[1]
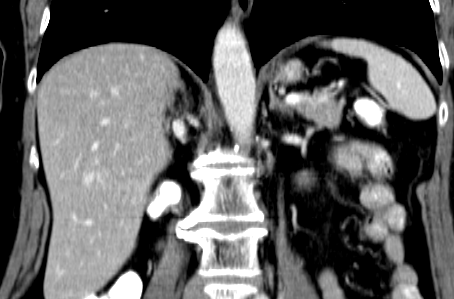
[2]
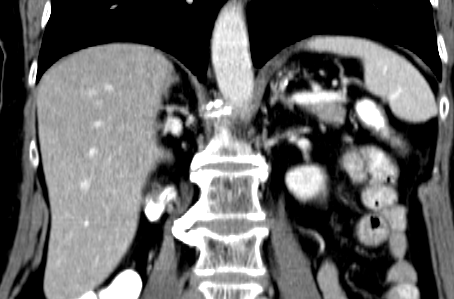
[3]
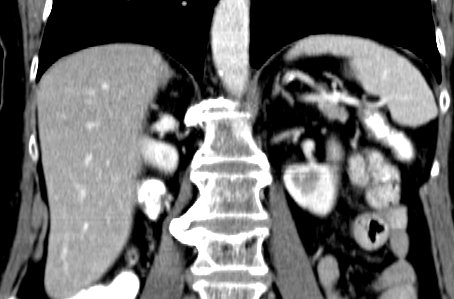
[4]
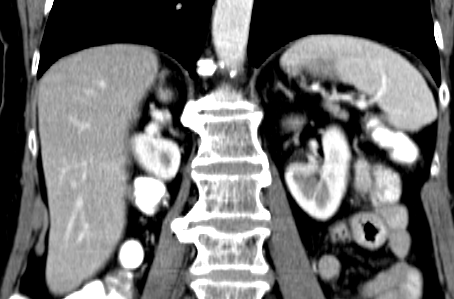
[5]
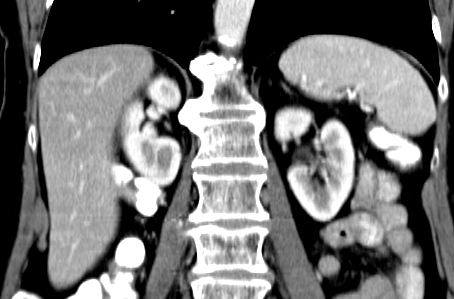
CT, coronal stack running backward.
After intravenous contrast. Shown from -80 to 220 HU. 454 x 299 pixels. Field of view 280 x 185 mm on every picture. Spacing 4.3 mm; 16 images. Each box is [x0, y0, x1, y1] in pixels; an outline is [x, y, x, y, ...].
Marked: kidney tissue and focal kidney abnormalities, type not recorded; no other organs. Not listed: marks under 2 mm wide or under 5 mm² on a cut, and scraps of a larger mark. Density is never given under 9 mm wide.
Left kidney: first seen on image 2. The right kidney comes into view on image 3. Images 1 to 5: no focal abnormality recorded.
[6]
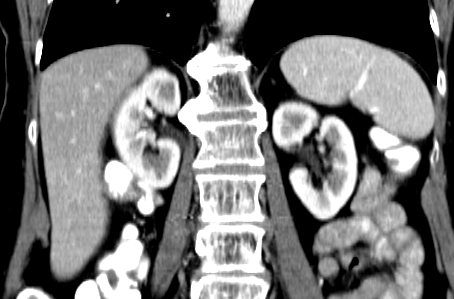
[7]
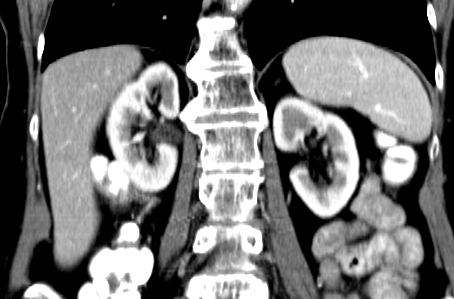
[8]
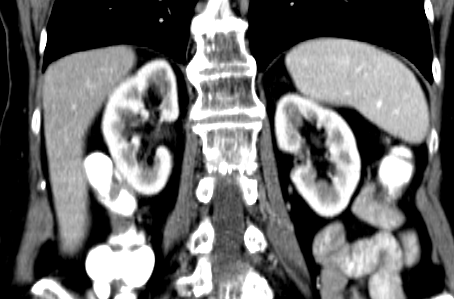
On image 6, right kidney [113, 68, 182, 190]. Images 6 to 8: no focal abnormality recorded.
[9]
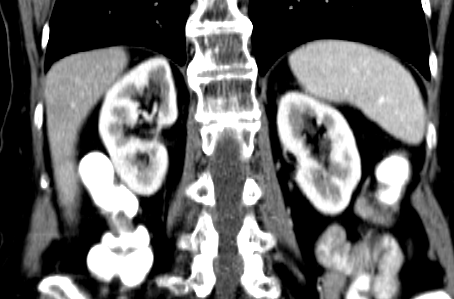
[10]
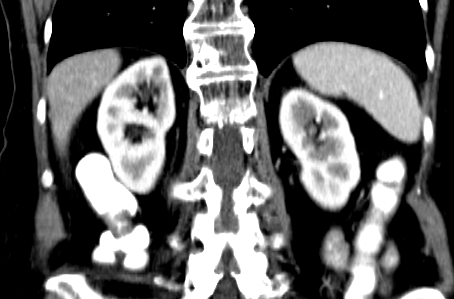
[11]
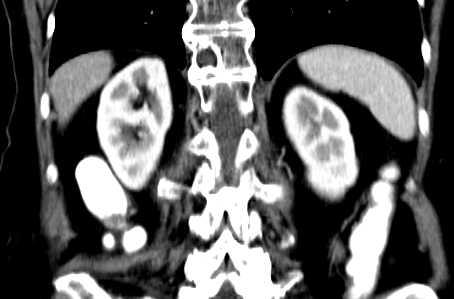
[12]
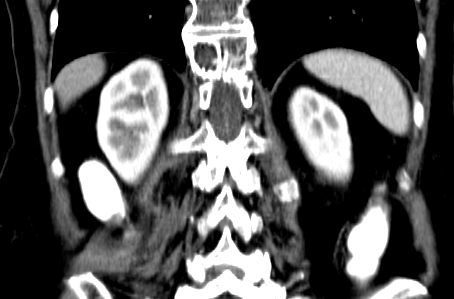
Image 11: right kidney [94, 52, 174, 191] and left kidney [282, 85, 360, 199].
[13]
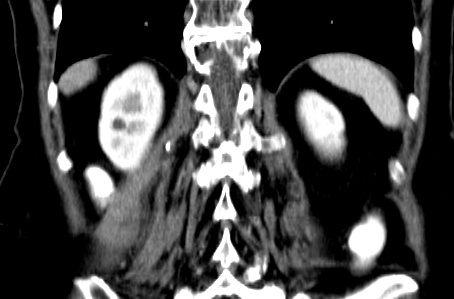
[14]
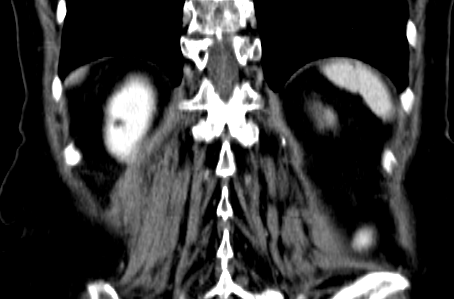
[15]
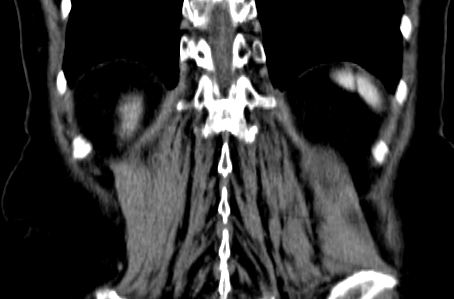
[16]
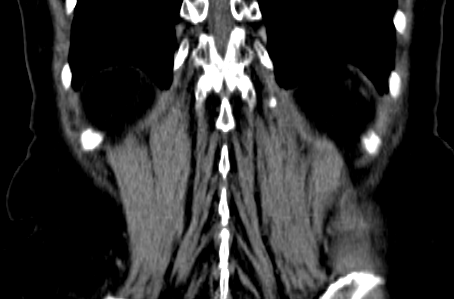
Image 15: right kidney [120, 100, 141, 134]. The right kidney has a focal abnormality of 9 by 8 mm, posterolateral mid portion, on images 13 to 14, widest on image 13 at [112, 116, 127, 131]. The left kidney ends on image 13. Right kidney: last seen on image 15.
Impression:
The right kidney measures about 8.5 cm from pole to pole (tissue volume about 90 mL), with one marked focal abnormality.
The left kidney measures about 9 cm from pole to pole (tissue volume about 90 mL), with no marked focal abnormalities.